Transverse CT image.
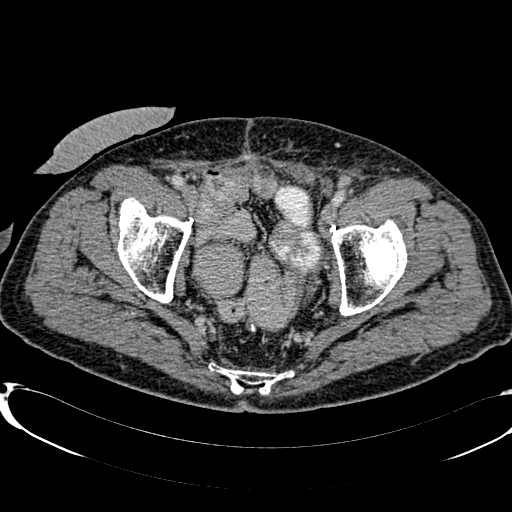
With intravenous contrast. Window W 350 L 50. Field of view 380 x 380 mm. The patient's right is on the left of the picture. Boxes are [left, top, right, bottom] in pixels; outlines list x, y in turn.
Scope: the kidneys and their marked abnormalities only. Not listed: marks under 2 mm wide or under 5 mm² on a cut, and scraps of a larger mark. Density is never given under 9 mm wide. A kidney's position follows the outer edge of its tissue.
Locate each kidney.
The slice lies below the level of the kidney, by roughly 12 cm; no kidney tissue is cut.
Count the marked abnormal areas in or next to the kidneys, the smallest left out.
None.